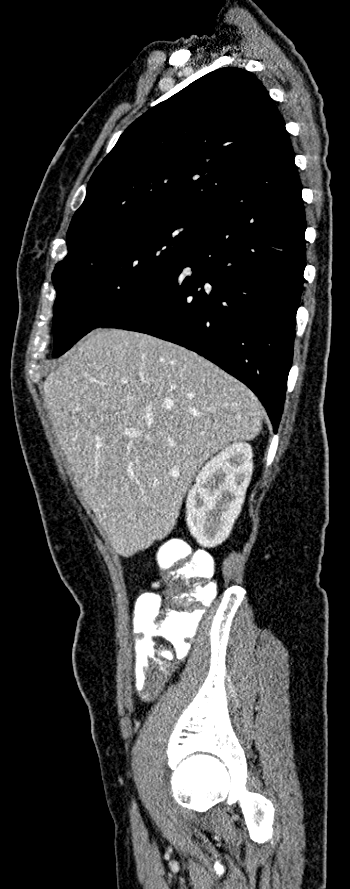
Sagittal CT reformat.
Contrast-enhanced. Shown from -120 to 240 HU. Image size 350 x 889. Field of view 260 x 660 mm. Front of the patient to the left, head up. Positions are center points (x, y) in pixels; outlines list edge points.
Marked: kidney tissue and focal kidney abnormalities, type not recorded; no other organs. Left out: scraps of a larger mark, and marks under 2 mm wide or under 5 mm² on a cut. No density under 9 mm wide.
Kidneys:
Right kidney tissue: outline (240, 444) (249, 445) (253, 456) (252, 473) (246, 485) (242, 505) (230, 527) (226, 539) (222, 543) (213, 548) (206, 548) (191, 534) (186, 505) (189, 494) (191, 492) (190, 489) (196, 482) (199, 473) (207, 463) (227, 447) (236, 446).
The right kidney shows no marked focal abnormality here.